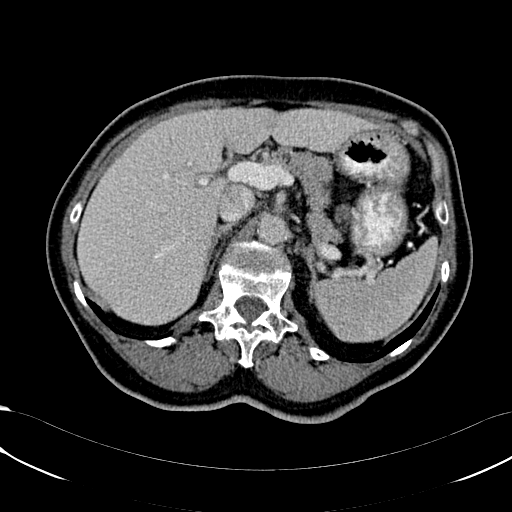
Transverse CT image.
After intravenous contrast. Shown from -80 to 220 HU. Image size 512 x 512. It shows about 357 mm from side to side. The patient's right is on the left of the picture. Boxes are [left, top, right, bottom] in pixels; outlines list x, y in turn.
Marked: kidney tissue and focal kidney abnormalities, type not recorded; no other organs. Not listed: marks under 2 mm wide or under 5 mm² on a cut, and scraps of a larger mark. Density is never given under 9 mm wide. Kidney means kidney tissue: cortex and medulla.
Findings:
The slice lies above the level of the kidneys, by less than 3 cm; no kidney tissue is cut.